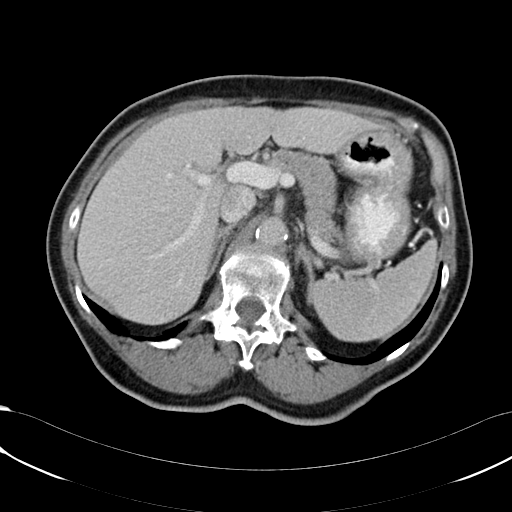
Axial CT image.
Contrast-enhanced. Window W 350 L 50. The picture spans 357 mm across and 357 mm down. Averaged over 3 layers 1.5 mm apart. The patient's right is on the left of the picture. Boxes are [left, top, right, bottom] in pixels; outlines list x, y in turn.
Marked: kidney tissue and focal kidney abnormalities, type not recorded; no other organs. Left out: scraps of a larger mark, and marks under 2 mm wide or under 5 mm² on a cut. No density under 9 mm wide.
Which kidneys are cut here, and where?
The slice lies above the level of the kidneys, by less than 3 cm; no kidney tissue is cut.
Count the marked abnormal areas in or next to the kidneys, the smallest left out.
None.